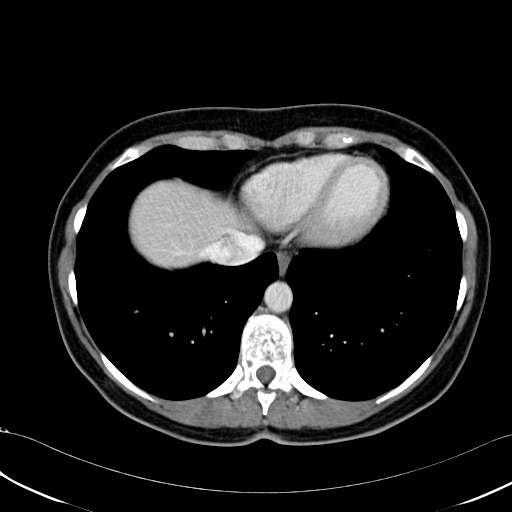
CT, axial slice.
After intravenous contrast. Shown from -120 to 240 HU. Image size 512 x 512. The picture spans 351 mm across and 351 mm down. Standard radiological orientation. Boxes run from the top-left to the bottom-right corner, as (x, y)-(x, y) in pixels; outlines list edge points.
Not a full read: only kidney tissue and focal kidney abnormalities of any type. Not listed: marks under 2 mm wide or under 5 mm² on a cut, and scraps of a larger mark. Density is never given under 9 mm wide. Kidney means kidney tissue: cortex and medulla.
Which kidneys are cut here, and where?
The slice lies above the level of the kidneys, by about 4 cm; no kidney tissue is cut.
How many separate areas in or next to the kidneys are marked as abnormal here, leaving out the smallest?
None.